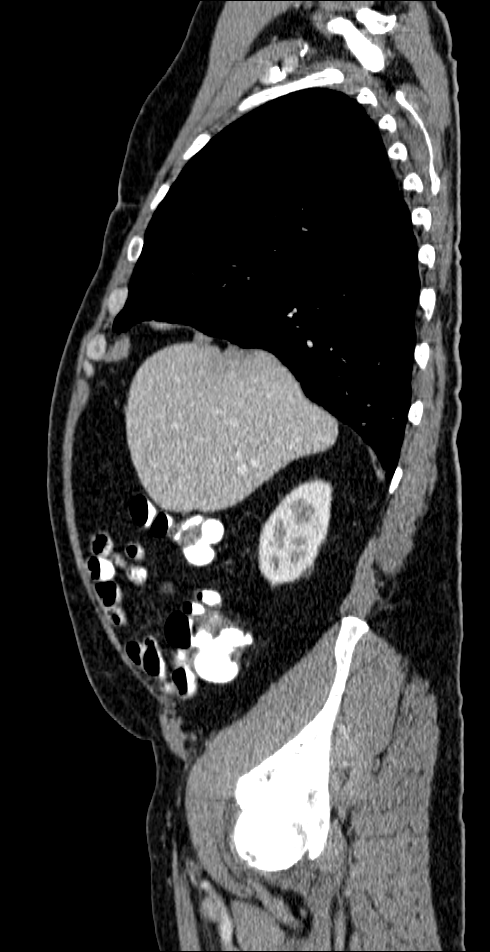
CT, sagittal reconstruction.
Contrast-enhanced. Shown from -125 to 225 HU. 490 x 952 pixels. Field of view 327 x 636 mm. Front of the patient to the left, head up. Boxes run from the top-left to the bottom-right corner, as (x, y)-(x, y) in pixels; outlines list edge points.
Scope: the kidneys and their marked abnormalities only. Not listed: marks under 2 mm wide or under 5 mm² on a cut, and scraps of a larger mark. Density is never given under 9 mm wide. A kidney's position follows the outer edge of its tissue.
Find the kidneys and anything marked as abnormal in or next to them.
Right kidney (258, 479)-(332, 586).
The right kidney shows no marked focal abnormality here.